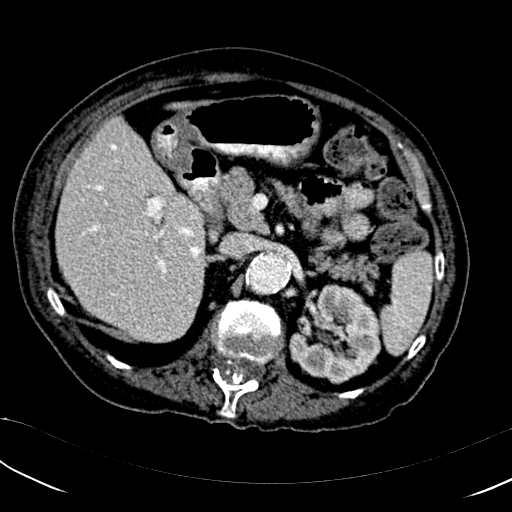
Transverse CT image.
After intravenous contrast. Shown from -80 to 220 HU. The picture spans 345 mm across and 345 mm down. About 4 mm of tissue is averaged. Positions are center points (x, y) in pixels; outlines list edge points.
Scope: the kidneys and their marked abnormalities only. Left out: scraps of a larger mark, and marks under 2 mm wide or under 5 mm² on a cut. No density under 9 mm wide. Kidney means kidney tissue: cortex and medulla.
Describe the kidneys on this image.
The right kidney is absent. Left kidney tissue: outline (328, 285) (337, 285) (341, 286) (342, 288) (349, 288) (356, 292) (357, 294) (361, 295) (364, 302) (370, 307) (372, 312) (374, 313) (375, 320) (377, 321) (378, 326) (378, 339) (380, 340) (380, 352) (375, 357) (375, 361) (368, 368) (367, 371) (357, 375) (356, 377) (351, 378) (350, 380) (344, 381) (343, 383) (332, 383) (325, 377) (316, 377) (315, 375) (309, 374) (308, 372) (304, 371) (301, 368) (301, 366) (292, 359) (291, 345) (289, 344) (291, 342) (292, 335) (300, 334) (311, 346) (312, 344) (321, 344) (322, 347) (331, 350) (336, 355) (346, 354) (350, 347) (347, 343) (346, 323) (340, 322) (337, 319) (329, 318) (328, 316) (322, 316) (318, 310) (319, 292) (325, 286), cut through its mid portion.
The left kidney shows no marked abnormality here.